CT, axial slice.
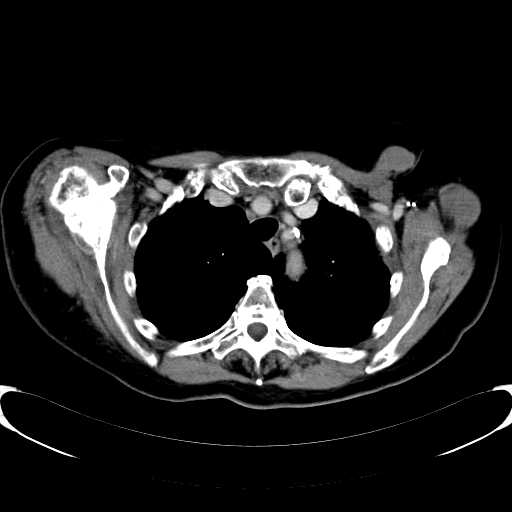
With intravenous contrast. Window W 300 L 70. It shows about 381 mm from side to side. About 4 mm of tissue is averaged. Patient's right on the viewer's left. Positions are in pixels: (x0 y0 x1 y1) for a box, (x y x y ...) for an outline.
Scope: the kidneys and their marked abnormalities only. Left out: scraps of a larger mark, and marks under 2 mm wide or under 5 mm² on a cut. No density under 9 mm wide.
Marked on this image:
The slice lies above the level of the kidneys, by roughly 16 cm; no kidney tissue is cut.